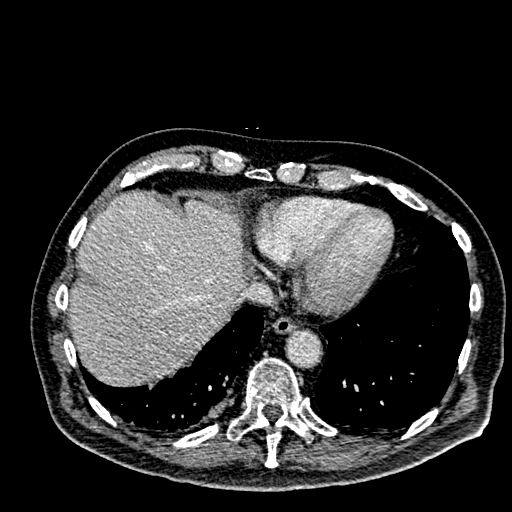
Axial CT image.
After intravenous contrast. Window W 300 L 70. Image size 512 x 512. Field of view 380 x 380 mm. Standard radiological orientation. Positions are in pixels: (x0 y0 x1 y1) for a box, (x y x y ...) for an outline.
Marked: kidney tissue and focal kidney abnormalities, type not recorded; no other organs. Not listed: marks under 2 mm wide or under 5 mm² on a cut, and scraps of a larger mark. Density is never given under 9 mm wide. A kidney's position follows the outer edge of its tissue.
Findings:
This slice is about 6 cm above the level of the kidney and shows no kidney.